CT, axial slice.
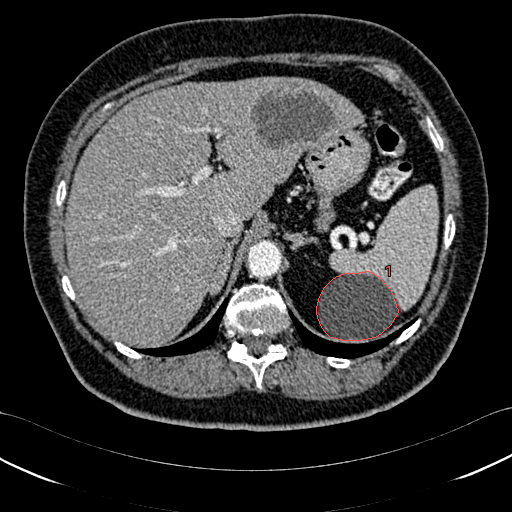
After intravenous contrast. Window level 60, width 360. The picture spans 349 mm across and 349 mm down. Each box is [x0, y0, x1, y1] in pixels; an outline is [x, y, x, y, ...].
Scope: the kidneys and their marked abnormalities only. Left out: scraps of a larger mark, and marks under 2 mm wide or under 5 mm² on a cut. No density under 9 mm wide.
The right kidney is not seen on this cut. No left kidney tissue is outlined on this cut, only the focal lesion.
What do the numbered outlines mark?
1. 54 mm focal lesion of the left kidney, mean about 10 HU, close to water in density.